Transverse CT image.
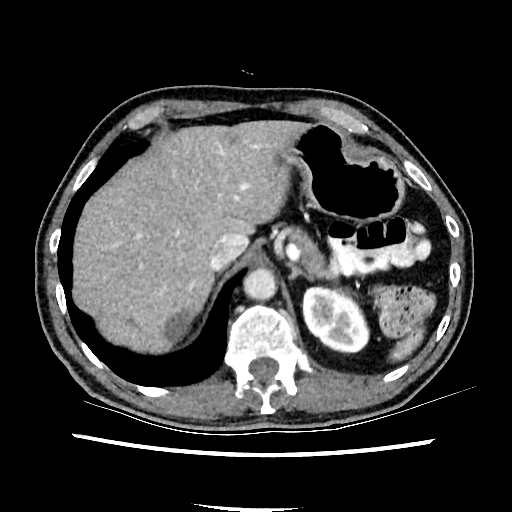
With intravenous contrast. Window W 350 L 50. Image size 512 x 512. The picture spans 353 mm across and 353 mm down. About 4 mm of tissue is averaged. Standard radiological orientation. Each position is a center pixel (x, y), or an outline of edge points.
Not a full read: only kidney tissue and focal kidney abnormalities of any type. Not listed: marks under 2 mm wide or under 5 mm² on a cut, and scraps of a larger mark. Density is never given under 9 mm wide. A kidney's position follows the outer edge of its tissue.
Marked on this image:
The right kidney is not seen on this cut. Left kidney tissue: outline (312, 287) (323, 287) (324, 289) (335, 290) (336, 292) (350, 297) (352, 301) (358, 306) (361, 314) (363, 315) (364, 321) (366, 322) (368, 331) (366, 345) (360, 351) (356, 351) (355, 353) (346, 353) (332, 350) (330, 347) (323, 344) (317, 336) (313, 335) (310, 332) (309, 327) (306, 323) (305, 313) (303, 312) (303, 299) (305, 298) (306, 290) (311, 289), at the level of its upper pole.